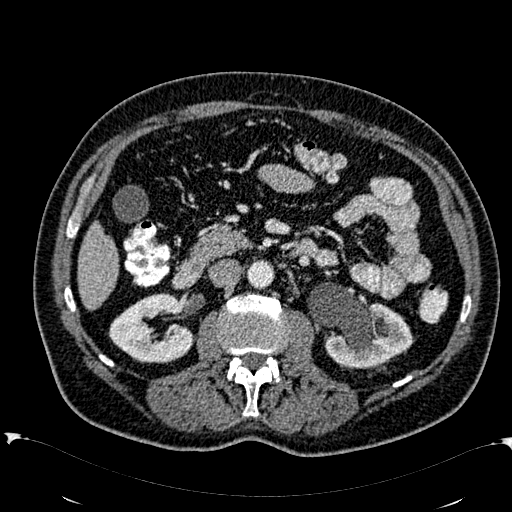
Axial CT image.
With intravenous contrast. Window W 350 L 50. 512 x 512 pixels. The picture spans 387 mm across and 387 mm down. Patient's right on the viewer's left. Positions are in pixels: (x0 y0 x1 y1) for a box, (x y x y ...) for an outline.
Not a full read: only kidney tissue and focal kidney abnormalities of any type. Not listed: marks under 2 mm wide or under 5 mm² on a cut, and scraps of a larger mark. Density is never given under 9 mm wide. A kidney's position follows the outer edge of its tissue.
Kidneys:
The right renal parenchyma is at (108 293 195 365). Left kidney (323 301 415 370).
No focal abnormality is marked in either kidney on this image.